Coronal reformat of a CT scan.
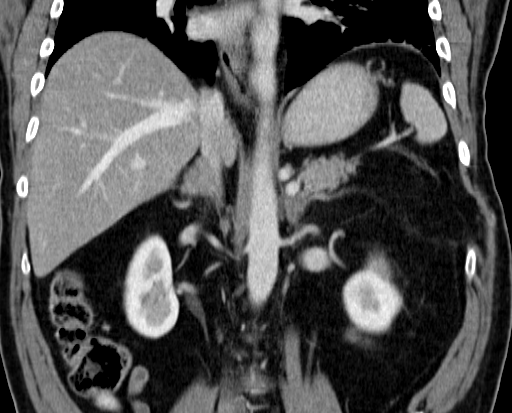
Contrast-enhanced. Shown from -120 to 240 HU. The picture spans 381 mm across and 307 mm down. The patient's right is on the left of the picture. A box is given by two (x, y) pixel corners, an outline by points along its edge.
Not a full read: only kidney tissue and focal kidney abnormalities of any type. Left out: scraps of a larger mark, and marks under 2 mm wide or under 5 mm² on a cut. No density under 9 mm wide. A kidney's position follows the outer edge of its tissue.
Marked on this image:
Right kidney (123, 235)-(181, 341). The left renal parenchyma is at (342, 259)-(403, 335).
No lesion is recorded in the right kidney on this cut.